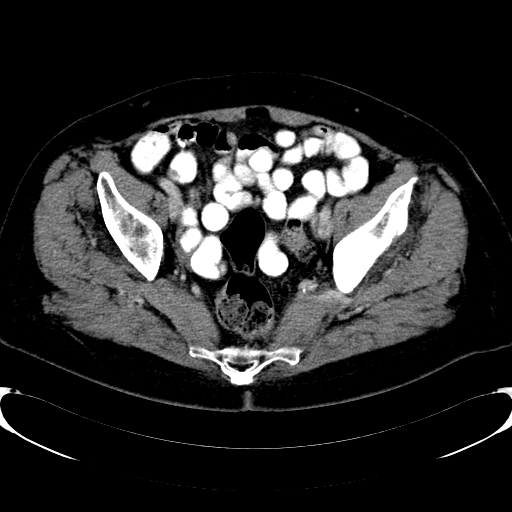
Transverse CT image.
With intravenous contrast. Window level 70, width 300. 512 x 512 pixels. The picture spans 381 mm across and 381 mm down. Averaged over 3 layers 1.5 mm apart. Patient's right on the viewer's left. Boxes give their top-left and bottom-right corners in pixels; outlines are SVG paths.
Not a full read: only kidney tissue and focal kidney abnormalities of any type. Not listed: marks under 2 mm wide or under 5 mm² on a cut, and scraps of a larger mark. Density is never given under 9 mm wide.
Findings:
This slice is roughly 9 cm below the level of the kidneys and shows no kidney.